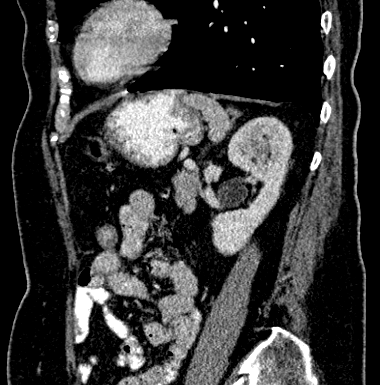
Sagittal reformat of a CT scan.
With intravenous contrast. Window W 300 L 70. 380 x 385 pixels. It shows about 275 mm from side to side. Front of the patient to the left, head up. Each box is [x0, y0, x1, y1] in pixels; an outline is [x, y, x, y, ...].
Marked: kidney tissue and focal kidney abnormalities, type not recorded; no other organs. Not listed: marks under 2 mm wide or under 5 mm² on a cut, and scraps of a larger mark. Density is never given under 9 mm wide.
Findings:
Left kidney [211, 114, 294, 257].
No abnormality is recorded in the left kidney on this cut.